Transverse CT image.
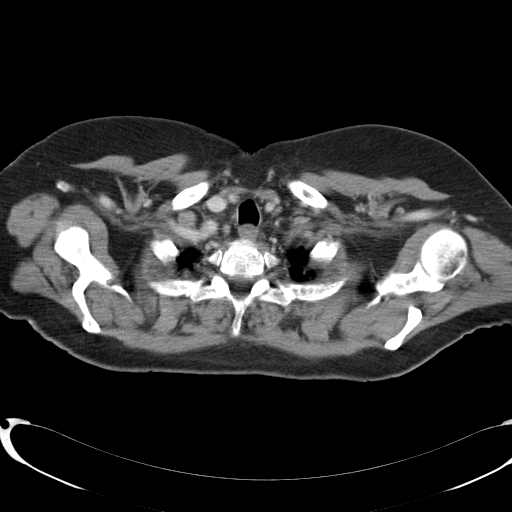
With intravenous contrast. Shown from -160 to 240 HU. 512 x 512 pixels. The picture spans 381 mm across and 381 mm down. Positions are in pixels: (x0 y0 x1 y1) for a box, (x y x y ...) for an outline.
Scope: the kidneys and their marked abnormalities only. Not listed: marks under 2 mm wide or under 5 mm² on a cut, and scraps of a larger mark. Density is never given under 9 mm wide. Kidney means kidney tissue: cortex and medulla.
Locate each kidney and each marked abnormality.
The slice lies above the level of the kidneys, by roughly 24 cm; no kidney tissue is cut.